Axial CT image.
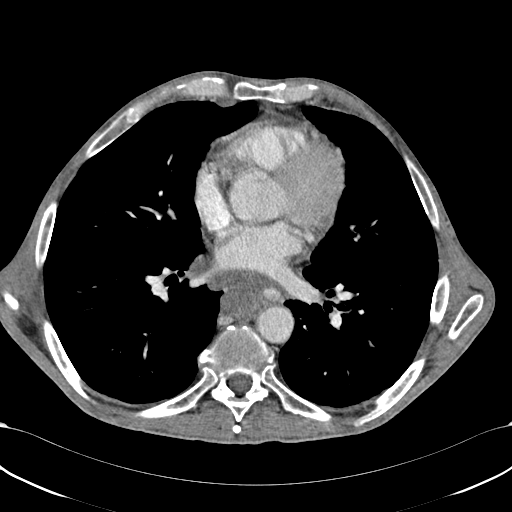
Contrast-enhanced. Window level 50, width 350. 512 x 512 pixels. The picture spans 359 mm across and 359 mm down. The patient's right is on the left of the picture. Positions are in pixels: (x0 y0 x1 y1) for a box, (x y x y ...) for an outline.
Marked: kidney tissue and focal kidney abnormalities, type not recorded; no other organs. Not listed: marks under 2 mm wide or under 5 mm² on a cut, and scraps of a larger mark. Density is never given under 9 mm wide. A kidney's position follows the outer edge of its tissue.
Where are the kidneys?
The slice lies above the level of the kidney, by roughly 15 cm; no kidney tissue is cut.
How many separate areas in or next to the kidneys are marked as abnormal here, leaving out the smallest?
None.